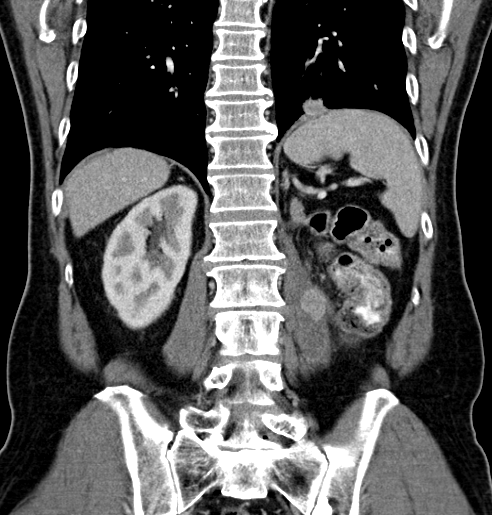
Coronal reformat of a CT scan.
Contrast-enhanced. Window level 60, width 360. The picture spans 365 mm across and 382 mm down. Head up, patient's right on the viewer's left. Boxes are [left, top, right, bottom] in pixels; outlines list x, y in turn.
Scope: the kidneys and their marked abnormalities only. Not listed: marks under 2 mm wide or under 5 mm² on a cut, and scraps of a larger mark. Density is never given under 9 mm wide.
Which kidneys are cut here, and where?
Right kidney [100, 183, 199, 329]. The left renal fossa holds no kidney.
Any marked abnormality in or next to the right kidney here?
No. The right kidney shows no marked lesion here.
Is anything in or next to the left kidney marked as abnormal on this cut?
No.